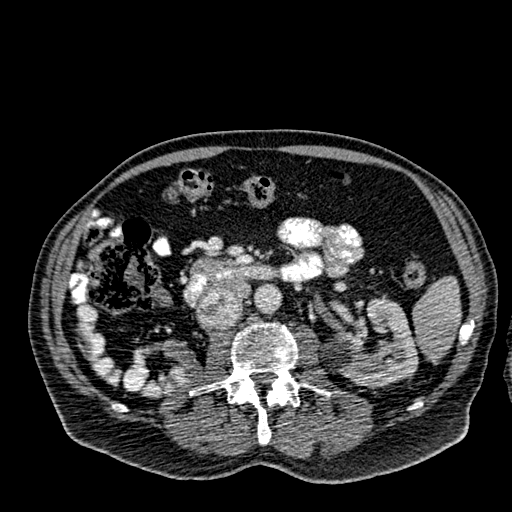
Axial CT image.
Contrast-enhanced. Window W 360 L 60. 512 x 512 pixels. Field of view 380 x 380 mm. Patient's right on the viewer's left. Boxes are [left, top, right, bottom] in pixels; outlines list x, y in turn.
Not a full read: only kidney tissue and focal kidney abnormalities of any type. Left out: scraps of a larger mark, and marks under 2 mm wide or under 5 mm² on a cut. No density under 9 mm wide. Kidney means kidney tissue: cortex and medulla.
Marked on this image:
The right renal parenchyma is at [195, 288, 243, 333]; the outlined structure lies near the midline and may not be kidney. Left kidney tissue: outline [373, 300, 391, 301, 403, 311, 409, 323, 413, 341, 416, 347, 416, 370, 409, 379, 394, 386, 360, 385, 334, 371, 346, 367, 349, 364, 352, 357, 352, 353, 349, 345, 343, 339, 336, 337, 337, 335, 350, 335, 377, 357, 387, 358, 393, 356, 393, 332, 393, 331, 392, 334, 389, 329, 382, 325, 372, 324, 368, 317, 369, 306, 371, 301], cut through its middle third.
26 x 25 mm lesion of the left kidney, medial part, at [318, 336, 353, 371]; attenuation near -15 HU, lower than the kidney tissue beside it (about 75 HU).
The right kidney shows no marked lesion here.